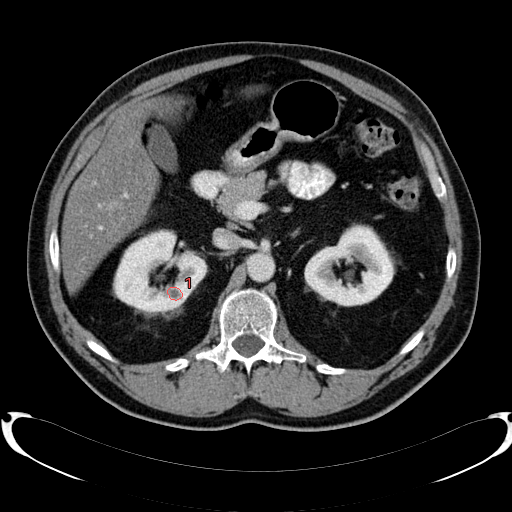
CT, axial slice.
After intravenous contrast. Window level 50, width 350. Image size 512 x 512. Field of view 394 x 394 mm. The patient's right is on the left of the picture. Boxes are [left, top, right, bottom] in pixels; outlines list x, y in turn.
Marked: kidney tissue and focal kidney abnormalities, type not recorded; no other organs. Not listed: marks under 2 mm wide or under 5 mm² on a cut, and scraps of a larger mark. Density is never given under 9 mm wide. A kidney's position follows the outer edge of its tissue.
Right kidney tissue: outline [158, 231, 172, 231, 177, 235, 177, 240, 170, 259, 164, 265, 158, 267, 150, 275, 148, 284, 151, 288, 158, 288, 162, 290, 165, 288, 167, 284, 174, 284, 180, 272, 179, 262, 183, 254, 189, 254, 204, 260, 208, 271, 206, 272, 206, 276, 189, 294, 187, 299, 179, 306, 163, 312, 149, 312, 134, 308, 121, 301, 116, 296, 115, 293, 114, 276, 116, 274, 121, 258, 129, 246, 137, 240]. Left kidney tissue: outline [355, 226, 367, 226, 373, 230, 392, 259, 393, 275, 388, 284, 388, 287, 375, 299, 359, 306, 342, 306, 324, 298, 313, 290, 305, 280, 304, 270, 307, 263, 319, 250, 326, 247, 336, 246, 346, 230].
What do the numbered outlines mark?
1. 10 by 8 mm abnormality of the right kidney, posteromedial part.